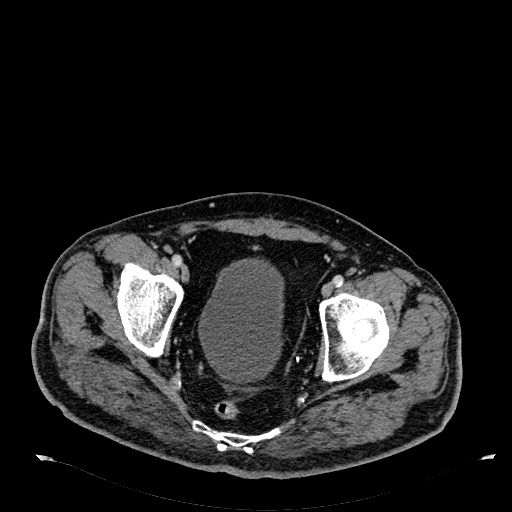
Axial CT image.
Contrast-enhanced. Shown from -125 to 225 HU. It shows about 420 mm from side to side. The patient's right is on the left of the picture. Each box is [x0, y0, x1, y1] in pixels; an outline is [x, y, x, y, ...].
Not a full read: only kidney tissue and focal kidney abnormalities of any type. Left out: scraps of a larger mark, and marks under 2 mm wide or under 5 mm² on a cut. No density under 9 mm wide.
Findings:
No kidney is on this slice, which lies roughly 16 cm below the level of the kidneys.